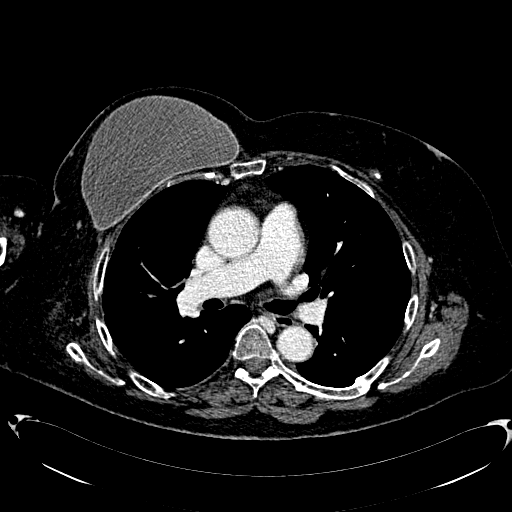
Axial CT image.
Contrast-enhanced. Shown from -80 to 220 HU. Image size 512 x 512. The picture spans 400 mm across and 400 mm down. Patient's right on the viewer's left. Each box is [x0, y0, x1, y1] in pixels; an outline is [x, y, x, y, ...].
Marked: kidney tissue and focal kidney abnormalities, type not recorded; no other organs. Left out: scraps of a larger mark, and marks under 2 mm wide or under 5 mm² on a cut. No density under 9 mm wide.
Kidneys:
The slice lies above the level of the kidneys, by roughly 15 cm; no kidney tissue is cut.